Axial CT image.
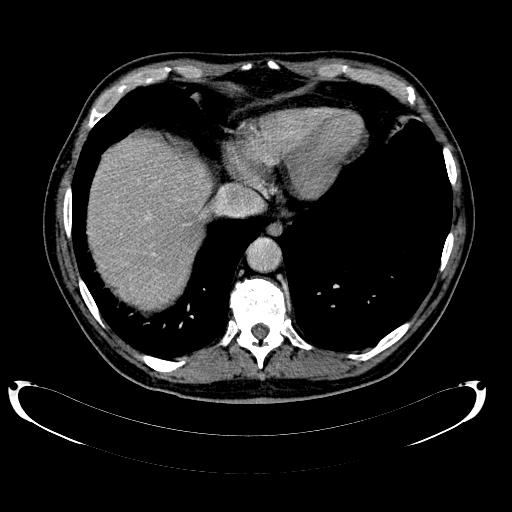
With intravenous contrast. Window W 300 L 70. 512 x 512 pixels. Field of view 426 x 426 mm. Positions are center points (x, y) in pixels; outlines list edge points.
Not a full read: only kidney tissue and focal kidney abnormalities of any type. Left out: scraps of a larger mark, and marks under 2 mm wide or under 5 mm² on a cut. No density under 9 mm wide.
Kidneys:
No kidney is on this slice, which lies about 5 cm above the level of the kidneys.